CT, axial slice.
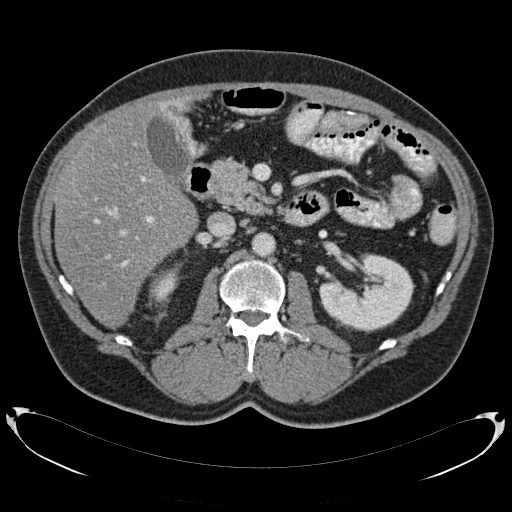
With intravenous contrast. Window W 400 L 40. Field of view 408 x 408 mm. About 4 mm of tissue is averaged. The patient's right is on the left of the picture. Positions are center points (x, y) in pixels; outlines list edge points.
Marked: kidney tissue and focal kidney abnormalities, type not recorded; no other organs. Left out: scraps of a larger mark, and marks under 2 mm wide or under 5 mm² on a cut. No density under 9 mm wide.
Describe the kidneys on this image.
Right kidney tissue: outline (168, 271) (174, 272) (174, 274) (176, 275) (176, 281) (174, 282) (173, 290) (169, 293) (166, 299) (159, 300) (154, 296) (153, 289) (154, 286) (157, 284) (157, 282) (162, 279) (163, 276) (167, 274); the slice crosses its upper pole. Left kidney tissue: outline (364, 255) (381, 256) (396, 262) (408, 272) (413, 287) (413, 292) (410, 297) (408, 306) (404, 312) (388, 325) (386, 325) (383, 328) (375, 330) (357, 329) (336, 319) (330, 315) (325, 309) (320, 296) (320, 287) (322, 285) (334, 284) (340, 286) (342, 289) (342, 288) (347, 291) (355, 293) (361, 300) (362, 300) (364, 298) (364, 292) (366, 290) (372, 289) (374, 286) (379, 285) (381, 283) (380, 281) (373, 279) (363, 272) (361, 257), at the level of its mid portion.
No focal abnormality is marked in either kidney on this image.